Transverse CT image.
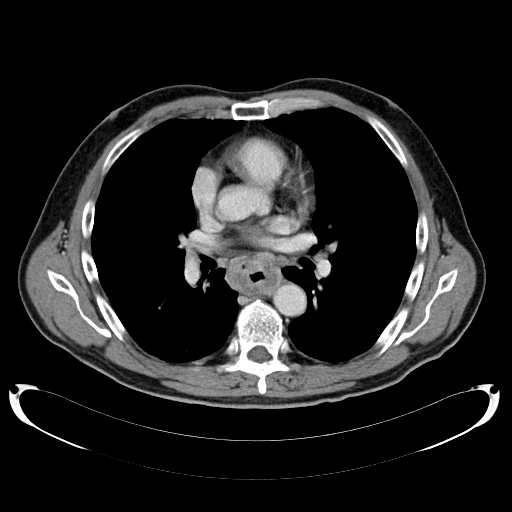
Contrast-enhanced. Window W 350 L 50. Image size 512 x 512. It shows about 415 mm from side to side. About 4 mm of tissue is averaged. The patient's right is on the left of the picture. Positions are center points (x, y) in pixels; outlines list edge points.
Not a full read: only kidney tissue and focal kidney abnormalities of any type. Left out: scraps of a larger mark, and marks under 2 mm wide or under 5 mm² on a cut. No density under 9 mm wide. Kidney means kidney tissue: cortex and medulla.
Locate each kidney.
This slice is about 13 cm above the level of the kidneys and shows no kidney.
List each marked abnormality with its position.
None.